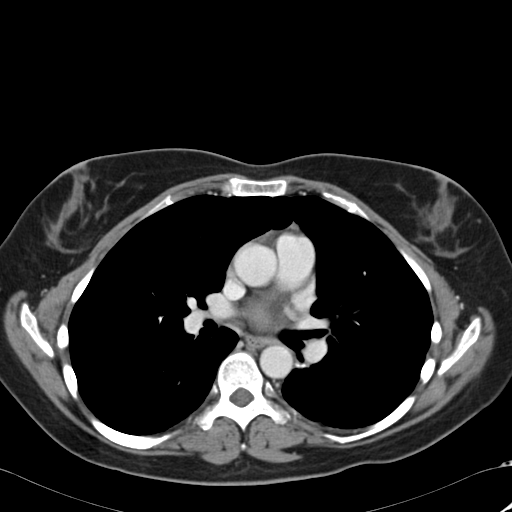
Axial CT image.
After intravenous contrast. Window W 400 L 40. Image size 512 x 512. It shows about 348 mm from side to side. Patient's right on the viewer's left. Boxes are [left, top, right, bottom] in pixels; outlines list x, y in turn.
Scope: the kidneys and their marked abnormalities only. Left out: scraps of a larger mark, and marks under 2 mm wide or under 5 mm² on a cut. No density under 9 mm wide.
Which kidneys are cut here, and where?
This slice is about 13 cm above the level of the kidneys and shows no kidney.
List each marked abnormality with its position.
None.